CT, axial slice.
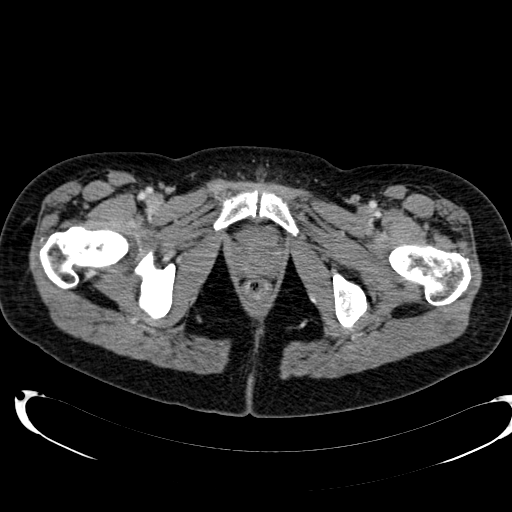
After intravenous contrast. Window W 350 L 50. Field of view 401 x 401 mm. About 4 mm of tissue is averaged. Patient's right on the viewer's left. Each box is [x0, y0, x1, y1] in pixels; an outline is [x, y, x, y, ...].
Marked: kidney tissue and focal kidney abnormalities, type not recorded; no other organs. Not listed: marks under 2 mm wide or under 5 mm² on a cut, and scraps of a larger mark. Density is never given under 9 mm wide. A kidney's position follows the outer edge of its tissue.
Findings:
The slice lies below the level of the kidneys, by about 16 cm; no kidney tissue is cut.